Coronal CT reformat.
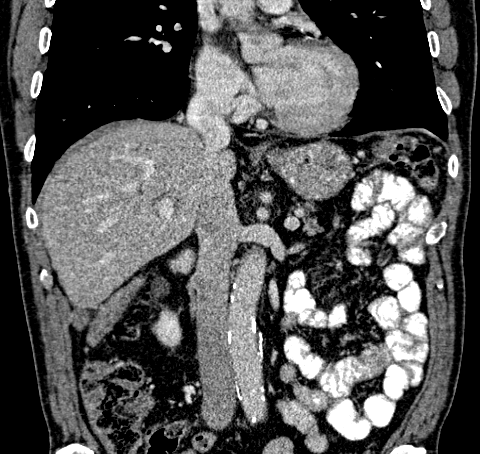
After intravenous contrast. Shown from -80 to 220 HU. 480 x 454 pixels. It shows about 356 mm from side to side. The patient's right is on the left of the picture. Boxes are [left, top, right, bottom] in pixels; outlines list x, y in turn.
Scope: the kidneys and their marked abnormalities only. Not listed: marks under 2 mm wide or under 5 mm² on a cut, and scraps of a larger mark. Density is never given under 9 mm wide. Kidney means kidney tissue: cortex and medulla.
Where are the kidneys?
Right kidney tissue: [153, 308, 184, 348]. The left kidney is not seen on this cut.
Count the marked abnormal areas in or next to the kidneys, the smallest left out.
One.
Abnormality of the right kidney, 15 by 14 mm, at [150, 275, 171, 295]; separate from the kidney tissue on this cut, joined to it elsewhere; attenuation near 10 HU, close to water in density.